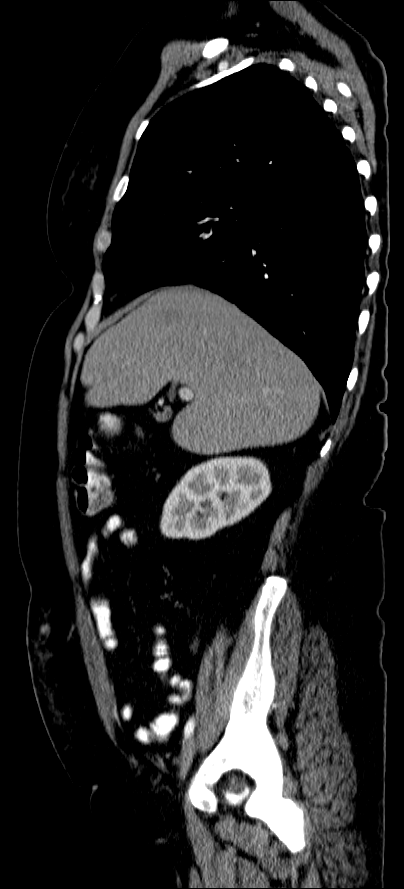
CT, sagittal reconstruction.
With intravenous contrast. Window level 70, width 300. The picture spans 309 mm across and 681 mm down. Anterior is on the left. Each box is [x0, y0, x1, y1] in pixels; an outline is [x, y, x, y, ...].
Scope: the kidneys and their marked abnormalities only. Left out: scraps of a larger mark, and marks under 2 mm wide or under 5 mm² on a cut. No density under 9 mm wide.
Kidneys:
Right kidney [158, 454, 273, 543].
No focal abnormality is marked in the right kidney on this image.